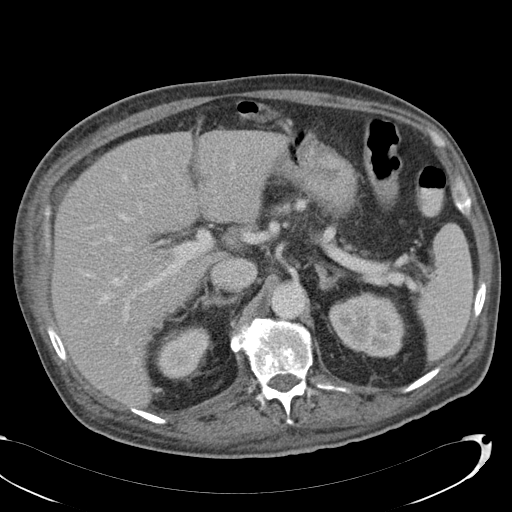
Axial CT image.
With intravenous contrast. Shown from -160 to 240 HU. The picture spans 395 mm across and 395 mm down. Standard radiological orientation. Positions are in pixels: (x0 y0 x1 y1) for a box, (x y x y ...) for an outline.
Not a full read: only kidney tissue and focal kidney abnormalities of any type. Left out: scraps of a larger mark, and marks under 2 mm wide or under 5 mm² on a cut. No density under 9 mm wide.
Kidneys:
The right renal parenchyma is at (155 326 212 379). Left kidney tissue: (327 292 406 360); the slice crosses its upper third.
No lesion is recorded in either kidney on this cut.